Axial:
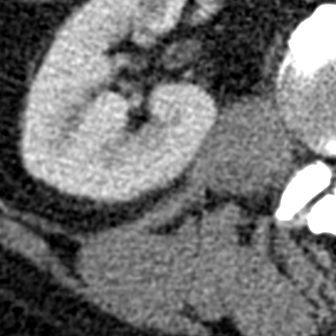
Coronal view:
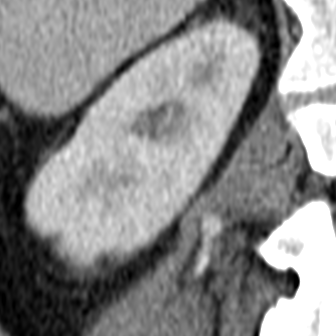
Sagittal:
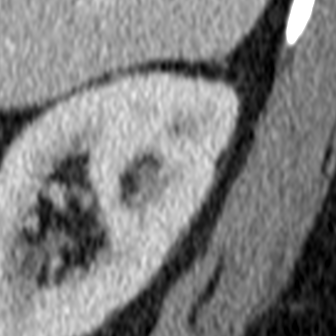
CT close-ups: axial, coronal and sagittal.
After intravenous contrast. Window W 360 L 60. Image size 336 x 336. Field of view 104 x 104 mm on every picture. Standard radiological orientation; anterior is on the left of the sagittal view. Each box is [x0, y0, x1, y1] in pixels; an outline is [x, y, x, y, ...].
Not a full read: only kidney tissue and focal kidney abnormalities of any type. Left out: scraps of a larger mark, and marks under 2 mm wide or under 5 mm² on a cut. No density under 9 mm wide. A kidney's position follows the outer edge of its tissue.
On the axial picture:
Right kidney [18, 0, 219, 204], at the level of its interpolar region.
No focal abnormality is marked in the right kidney on this image.
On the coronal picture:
Right kidney tissue: [25, 11, 261, 270].
No focal abnormality is marked in the right kidney on this image.
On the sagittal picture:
Right kidney tissue: [0, 72, 242, 335] (partly outside the picture).
No focal abnormality is marked in the right kidney on this image.